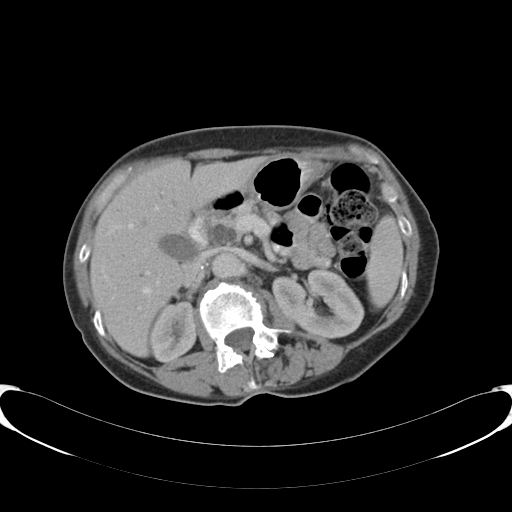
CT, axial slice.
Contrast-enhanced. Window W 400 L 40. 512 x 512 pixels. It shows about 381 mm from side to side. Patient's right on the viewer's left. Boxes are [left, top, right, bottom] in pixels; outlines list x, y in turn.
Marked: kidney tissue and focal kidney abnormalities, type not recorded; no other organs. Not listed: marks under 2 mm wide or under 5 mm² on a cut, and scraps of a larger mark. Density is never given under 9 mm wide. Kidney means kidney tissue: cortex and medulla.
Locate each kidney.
Right kidney tissue: [148, 300, 198, 365], at the level of its upper pole. The left renal parenchyma is at [270, 267, 366, 339]; the slice crosses its mid portion.
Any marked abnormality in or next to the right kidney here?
No. No lesion is recorded in the right kidney on this cut.
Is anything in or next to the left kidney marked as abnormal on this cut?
No. No lesion is recorded in the left kidney on this cut.